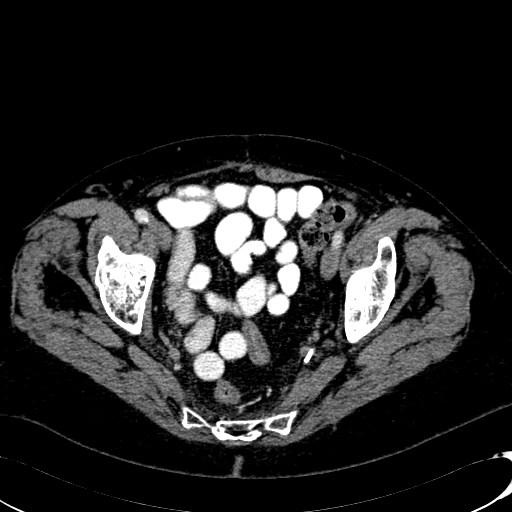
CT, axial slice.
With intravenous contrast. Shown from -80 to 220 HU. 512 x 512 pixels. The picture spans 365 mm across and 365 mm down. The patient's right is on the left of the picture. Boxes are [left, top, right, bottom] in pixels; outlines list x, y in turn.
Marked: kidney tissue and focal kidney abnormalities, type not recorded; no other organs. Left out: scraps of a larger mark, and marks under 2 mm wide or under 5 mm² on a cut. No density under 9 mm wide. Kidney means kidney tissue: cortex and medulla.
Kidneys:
No kidney is on this slice, which lies roughly 11 cm below the level of the kidneys.